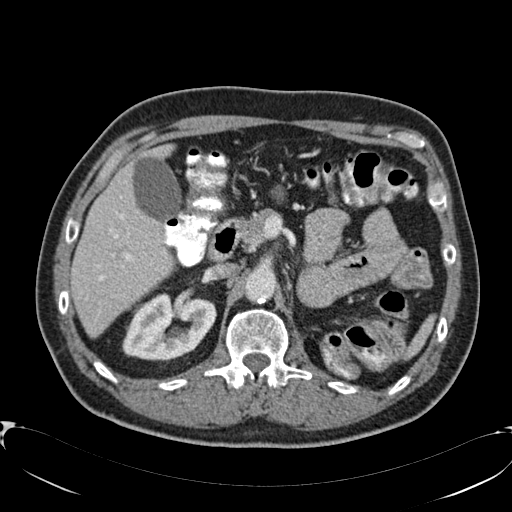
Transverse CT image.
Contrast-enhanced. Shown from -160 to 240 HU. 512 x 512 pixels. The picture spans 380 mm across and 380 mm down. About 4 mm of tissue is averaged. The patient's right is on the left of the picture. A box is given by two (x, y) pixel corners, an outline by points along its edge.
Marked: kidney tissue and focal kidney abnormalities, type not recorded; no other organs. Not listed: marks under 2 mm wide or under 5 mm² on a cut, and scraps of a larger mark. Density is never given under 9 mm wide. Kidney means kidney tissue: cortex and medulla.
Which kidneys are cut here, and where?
Right kidney tissue: outline (163, 295) (167, 295) (170, 299) (173, 315) (169, 325) (163, 332) (163, 334) (165, 336) (170, 337) (176, 335) (176, 338) (177, 334) (185, 332) (191, 327) (192, 321) (183, 319) (180, 316) (182, 307) (187, 302) (191, 301) (201, 300) (209, 302) (213, 305) (216, 310) (216, 315) (212, 326) (203, 339) (193, 350) (172, 359) (148, 359) (125, 354) (126, 353) (123, 350) (123, 341) (127, 337) (132, 322) (136, 315) (153, 300). The left renal fossa holds no kidney.
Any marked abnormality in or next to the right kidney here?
No. No focal abnormality is marked in the right kidney on this image.
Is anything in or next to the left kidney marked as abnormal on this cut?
No.